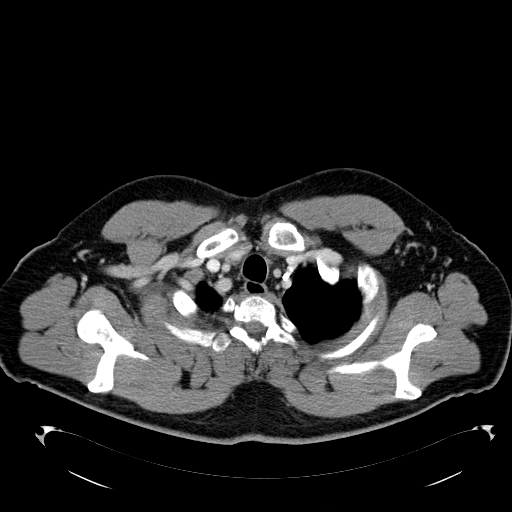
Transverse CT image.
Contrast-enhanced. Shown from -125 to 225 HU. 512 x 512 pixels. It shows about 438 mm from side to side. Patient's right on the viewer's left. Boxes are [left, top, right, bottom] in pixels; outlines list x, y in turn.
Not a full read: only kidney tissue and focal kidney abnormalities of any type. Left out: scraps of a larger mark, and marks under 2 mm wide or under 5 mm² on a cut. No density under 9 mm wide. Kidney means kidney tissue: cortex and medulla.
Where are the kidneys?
This slice is about 26 cm above the level of the kidneys and shows no kidney.
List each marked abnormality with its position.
None.